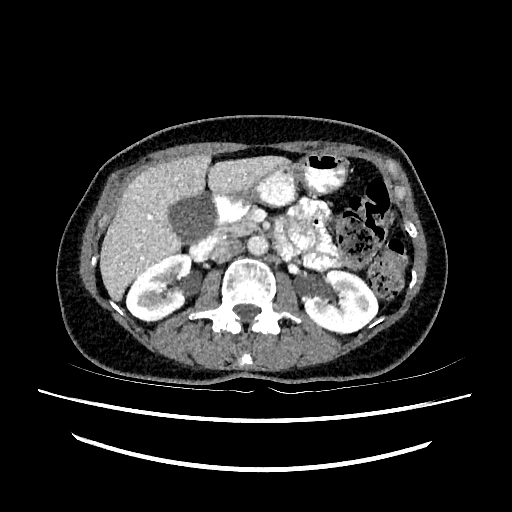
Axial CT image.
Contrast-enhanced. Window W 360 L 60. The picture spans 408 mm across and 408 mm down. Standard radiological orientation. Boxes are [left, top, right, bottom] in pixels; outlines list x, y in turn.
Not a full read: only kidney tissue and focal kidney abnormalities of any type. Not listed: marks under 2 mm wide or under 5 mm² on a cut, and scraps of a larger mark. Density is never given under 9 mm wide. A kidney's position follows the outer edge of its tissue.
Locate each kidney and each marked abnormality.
Right kidney [124, 252, 194, 323], at the level of its middle third. Left kidney tissue: [303, 269, 380, 336]; the slice crosses its middle third.
No focal abnormality is marked in either kidney on this image.